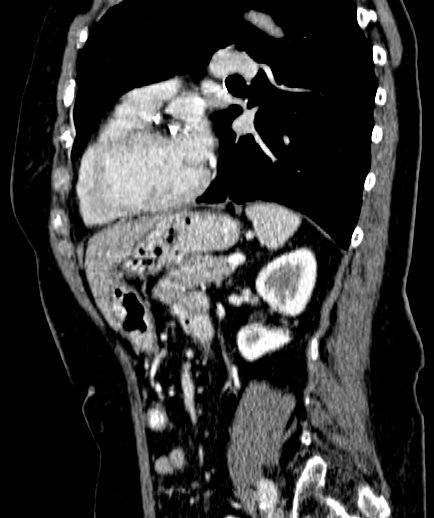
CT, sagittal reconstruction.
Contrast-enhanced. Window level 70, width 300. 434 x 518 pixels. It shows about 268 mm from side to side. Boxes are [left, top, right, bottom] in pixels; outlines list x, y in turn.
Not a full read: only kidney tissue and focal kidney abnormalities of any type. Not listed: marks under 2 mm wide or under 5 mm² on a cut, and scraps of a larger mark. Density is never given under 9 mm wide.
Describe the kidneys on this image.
Left kidney tissue: in two parts, outline [247, 323, 266, 323, 271, 328, 286, 328, 290, 333, 289, 342, 285, 343, 271, 352, 265, 353, 255, 360, 247, 360, 242, 356, 237, 345, 237, 336, 240, 329] and outline [299, 248, 309, 248, 313, 253, 316, 261, 316, 281, 314, 284, 313, 291, 311, 293, 310, 301, 306, 305, 305, 310, 299, 316, 283, 316, 277, 311, 273, 311, 269, 305, 264, 301, 263, 298, 259, 296, 256, 291, 256, 280, 259, 276, 259, 273, 270, 262, 283, 255, 284, 253, 291, 253].
No focal lesion is recorded in the left kidney on this cut.